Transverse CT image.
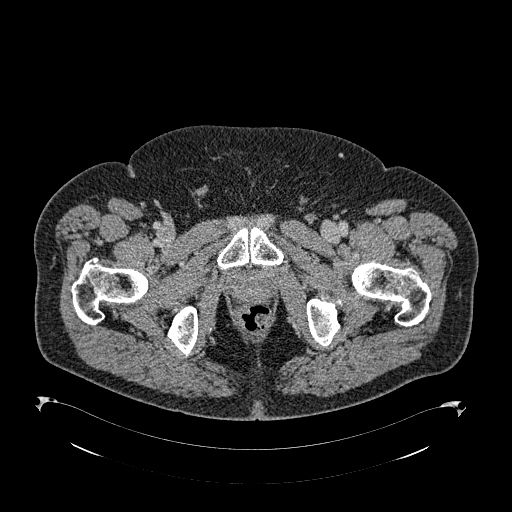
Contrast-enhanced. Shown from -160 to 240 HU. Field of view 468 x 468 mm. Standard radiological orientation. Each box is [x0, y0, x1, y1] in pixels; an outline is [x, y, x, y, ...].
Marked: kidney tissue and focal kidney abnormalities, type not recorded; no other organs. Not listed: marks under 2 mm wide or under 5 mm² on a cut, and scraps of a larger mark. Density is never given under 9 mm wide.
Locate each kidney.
No kidney is on this slice, which lies about 24 cm below the level of the kidneys.
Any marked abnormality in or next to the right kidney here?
No.
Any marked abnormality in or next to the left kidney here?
No.